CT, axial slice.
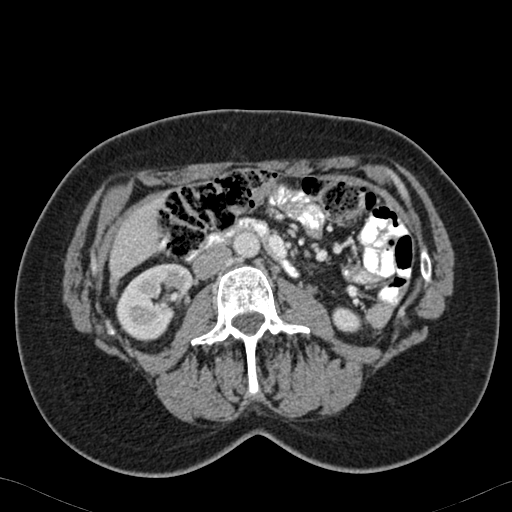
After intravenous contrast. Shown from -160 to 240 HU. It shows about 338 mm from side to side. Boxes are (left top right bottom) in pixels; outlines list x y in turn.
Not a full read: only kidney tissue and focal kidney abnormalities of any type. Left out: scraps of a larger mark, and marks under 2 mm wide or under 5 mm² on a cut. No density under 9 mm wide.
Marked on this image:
Right kidney tissue: (114 262 195 342). Left kidney (331 307 364 334), at the level of its lower pole.
No focal abnormality is recorded in either kidney on this cut.